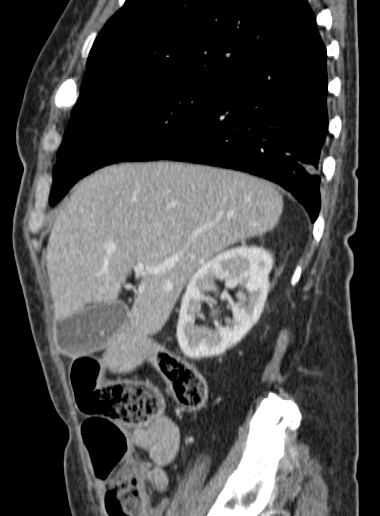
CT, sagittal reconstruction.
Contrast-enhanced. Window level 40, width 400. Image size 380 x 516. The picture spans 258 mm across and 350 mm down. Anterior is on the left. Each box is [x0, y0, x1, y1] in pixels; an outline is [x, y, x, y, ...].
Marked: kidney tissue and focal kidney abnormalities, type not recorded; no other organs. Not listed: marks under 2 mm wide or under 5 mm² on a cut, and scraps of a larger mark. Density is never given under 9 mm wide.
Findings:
The right renal parenchyma is at [175, 244, 276, 363].
The right kidney shows no marked focal lesion here.